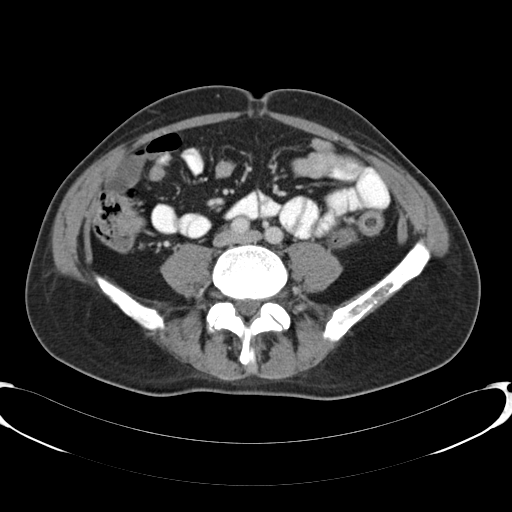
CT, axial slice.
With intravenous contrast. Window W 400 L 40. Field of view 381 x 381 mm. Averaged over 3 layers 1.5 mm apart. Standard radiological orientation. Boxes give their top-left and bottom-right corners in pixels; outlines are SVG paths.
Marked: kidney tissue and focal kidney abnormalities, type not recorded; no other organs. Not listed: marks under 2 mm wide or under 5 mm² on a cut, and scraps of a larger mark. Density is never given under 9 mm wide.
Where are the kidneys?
No kidney is on this slice, which lies roughly 4 cm below the level of the kidneys.
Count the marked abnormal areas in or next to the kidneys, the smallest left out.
None.